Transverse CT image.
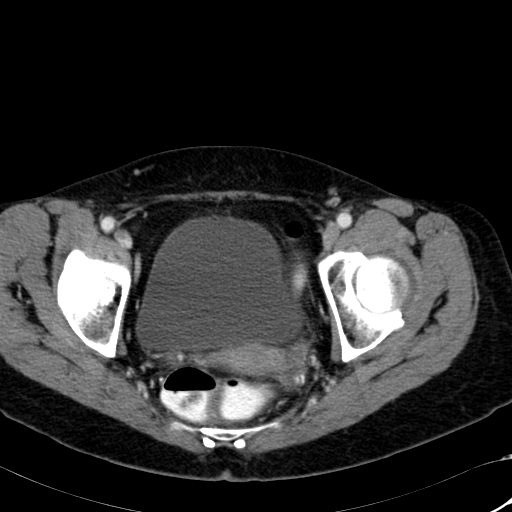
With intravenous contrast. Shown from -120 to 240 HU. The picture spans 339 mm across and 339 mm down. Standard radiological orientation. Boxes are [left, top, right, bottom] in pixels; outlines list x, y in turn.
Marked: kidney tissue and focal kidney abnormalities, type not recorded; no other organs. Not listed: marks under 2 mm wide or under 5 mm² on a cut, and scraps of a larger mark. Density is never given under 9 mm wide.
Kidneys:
This slice is roughly 15 cm below the level of the kidney and shows no kidney.